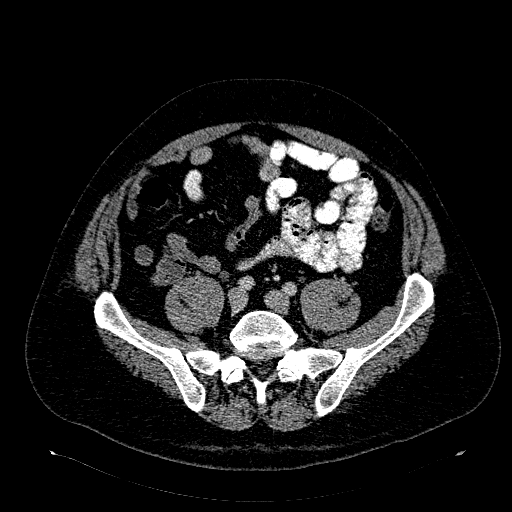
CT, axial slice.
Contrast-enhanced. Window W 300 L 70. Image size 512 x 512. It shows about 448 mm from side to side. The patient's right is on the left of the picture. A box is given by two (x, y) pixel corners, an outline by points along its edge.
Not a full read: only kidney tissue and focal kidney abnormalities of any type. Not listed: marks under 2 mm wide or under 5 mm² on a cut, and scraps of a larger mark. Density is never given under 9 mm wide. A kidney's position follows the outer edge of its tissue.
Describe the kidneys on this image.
The slice lies below the level of the kidneys, by about 8 cm; no kidney tissue is cut.